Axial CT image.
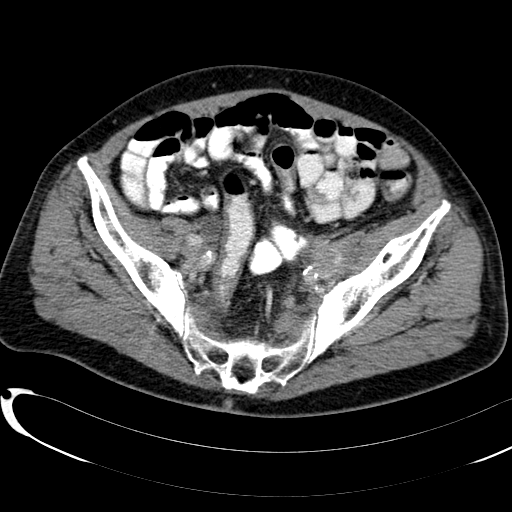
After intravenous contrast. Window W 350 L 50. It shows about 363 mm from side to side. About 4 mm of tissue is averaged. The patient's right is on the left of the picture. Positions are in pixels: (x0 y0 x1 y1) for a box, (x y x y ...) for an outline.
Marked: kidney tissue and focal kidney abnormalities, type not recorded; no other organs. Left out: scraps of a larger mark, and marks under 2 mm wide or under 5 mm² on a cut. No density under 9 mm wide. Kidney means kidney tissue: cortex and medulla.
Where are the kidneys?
The slice lies below the level of the kidneys, by about 6 cm; no kidney tissue is cut.
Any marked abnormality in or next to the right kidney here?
No.
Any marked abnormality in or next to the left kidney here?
No.